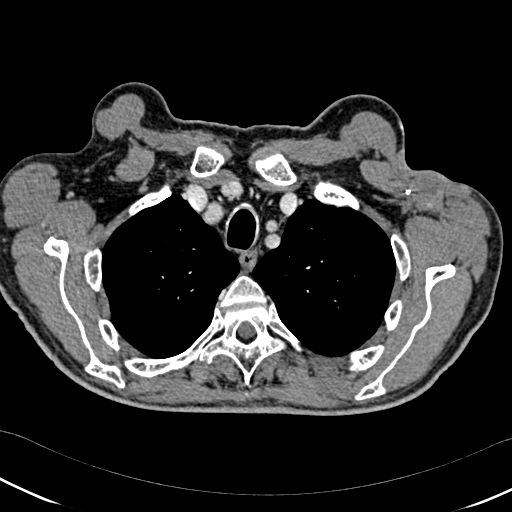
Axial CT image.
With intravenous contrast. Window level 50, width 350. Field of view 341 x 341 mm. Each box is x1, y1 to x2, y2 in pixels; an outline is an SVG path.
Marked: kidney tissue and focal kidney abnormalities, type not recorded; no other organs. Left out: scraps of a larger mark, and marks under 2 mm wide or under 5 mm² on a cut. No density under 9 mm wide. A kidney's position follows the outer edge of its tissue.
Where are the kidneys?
This slice is about 21 cm above the level of the kidneys and shows no kidney.
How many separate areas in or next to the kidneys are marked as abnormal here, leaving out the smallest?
None.